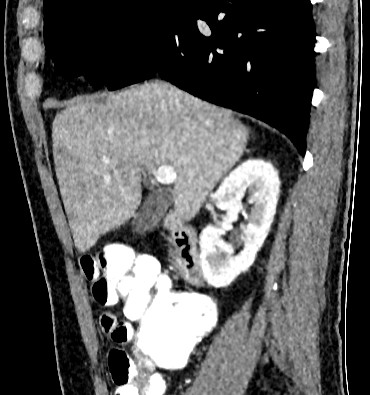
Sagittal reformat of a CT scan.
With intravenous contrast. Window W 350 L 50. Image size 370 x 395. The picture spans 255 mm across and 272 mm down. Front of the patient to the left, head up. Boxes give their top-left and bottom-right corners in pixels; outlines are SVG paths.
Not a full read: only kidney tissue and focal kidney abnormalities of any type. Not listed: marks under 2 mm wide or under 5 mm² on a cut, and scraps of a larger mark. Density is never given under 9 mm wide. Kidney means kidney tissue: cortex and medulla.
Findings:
The right renal parenchyma is at x1=198 y1=155 x2=280 y2=289.
The right kidney shows no marked lesion here.